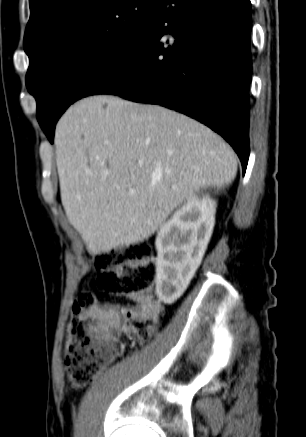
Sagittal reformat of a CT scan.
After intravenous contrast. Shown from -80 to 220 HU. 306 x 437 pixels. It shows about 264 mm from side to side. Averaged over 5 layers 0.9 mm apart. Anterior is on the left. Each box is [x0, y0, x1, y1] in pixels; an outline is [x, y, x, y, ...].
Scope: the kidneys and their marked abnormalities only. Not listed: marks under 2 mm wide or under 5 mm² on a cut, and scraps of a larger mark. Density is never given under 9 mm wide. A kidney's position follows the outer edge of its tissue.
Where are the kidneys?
The right renal parenchyma is at [152, 196, 217, 306].
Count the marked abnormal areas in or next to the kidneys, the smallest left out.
Three.
- Abnormality of the right kidney, at [162, 252, 168, 258]; only its edge is cut here.
- Abnormality of the right kidney, lower pole, 0.7 x 0.4 cm, at [169, 286, 177, 295].
- Right renal abnormality, at [210, 194, 216, 199]; only its edge is cut here.